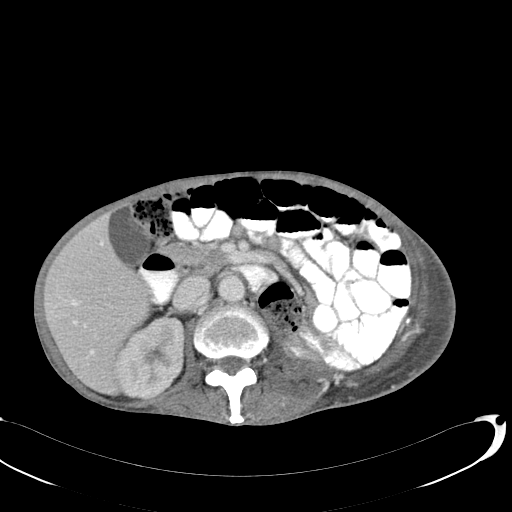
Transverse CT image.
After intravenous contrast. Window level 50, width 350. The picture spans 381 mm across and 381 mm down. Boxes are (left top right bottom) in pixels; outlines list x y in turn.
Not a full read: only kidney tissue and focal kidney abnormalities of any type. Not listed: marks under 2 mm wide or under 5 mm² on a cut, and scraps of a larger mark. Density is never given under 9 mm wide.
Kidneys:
Right kidney tissue: (114 316 186 401); the slice crosses its upper third. The left kidney is not seen on this cut.
No focal abnormality is marked in the right kidney on this image.